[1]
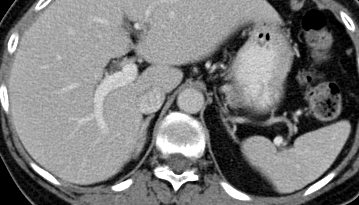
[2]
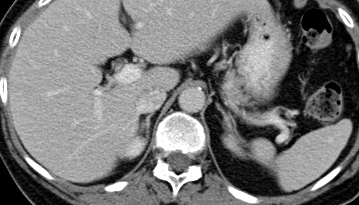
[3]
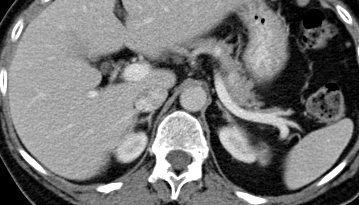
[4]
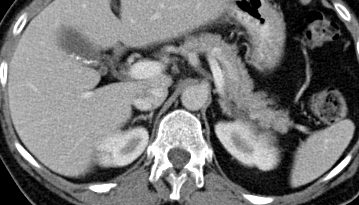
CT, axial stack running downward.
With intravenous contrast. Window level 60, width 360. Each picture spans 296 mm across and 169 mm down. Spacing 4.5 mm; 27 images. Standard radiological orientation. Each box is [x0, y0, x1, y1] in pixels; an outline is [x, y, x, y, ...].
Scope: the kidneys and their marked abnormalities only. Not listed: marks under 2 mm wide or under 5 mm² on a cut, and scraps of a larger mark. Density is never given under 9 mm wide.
The left kidney comes into view on image 2. The right kidney comes into view on image 2. No focal abnormality is marked on images 1 to 4.
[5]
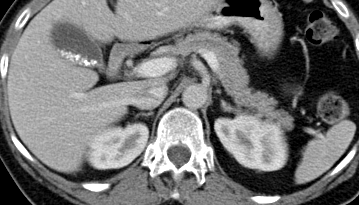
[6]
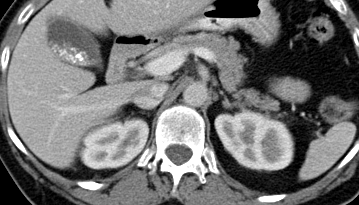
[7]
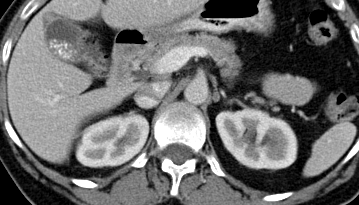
On image 6, right kidney [80, 117, 151, 171] and left kidney [213, 110, 296, 172]. No focal abnormality is marked on images 5 to 7.
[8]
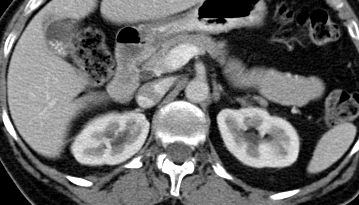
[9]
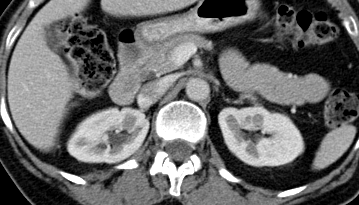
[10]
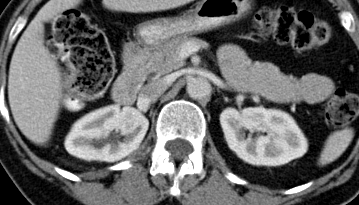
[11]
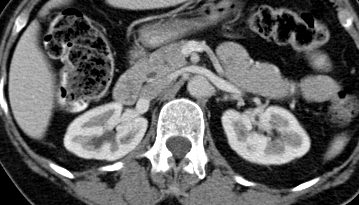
On image 8, right kidney [70, 110, 152, 167] and left kidney [215, 105, 302, 170]. No focal abnormality is marked on images 8 to 11.
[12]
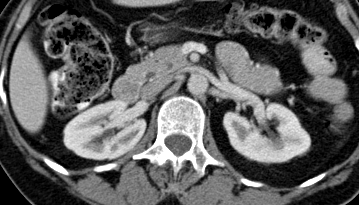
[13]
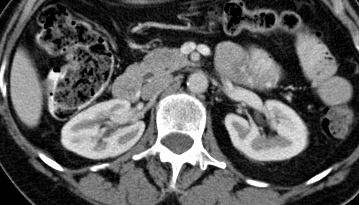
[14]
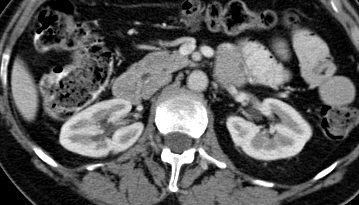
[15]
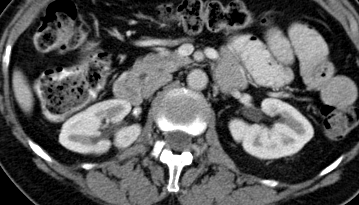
Image 13: right kidney [60, 98, 147, 161] and left kidney [223, 99, 310, 164]. Images 12 to 15: no focal abnormality recorded.
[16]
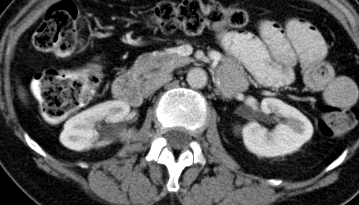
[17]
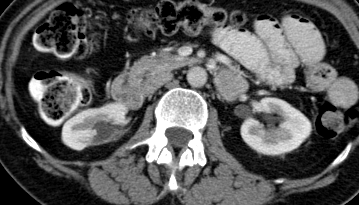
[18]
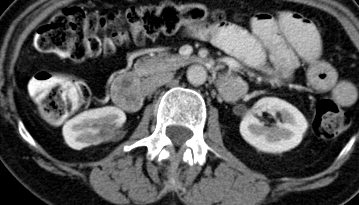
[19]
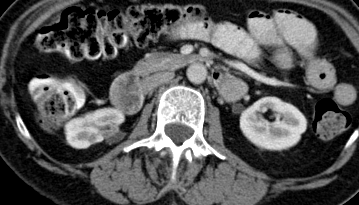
On image 17, right kidney [60, 101, 128, 153] and left kidney [239, 95, 314, 158]. Images 16 to 19: no focal abnormality recorded.
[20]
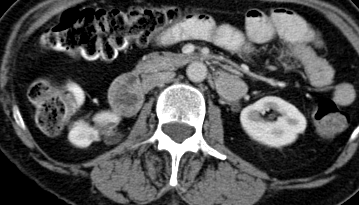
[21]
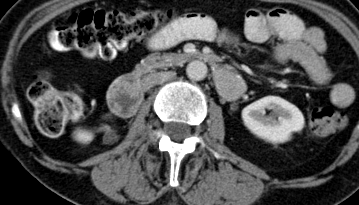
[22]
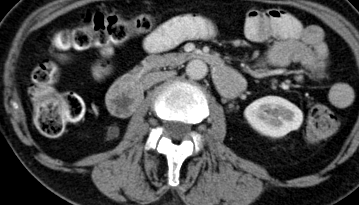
On image 20, right kidney [67, 110, 122, 149] and left kidney [238, 94, 308, 149]. Images 20 to 22: no focal abnormality recorded. The right kidney ends on image 21.
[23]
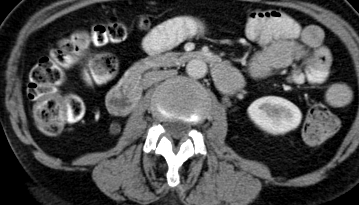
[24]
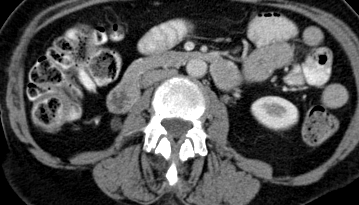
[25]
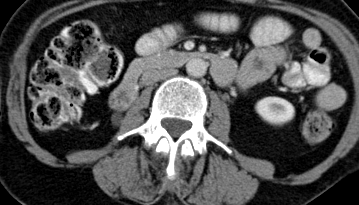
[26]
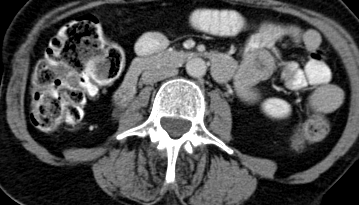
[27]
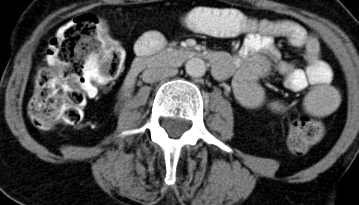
Image 27: left kidney [268, 99, 285, 114]. Images 23 to 27: no focal abnormality recorded. Left kidney: last seen on image 27.
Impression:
Right kidney: about 10.5 cm long, about 130 mL of kidney tissue, no marked focal abnormalities.
Left kidney: about 12.5 cm long, about 180 mL of kidney tissue, no marked focal abnormalities.